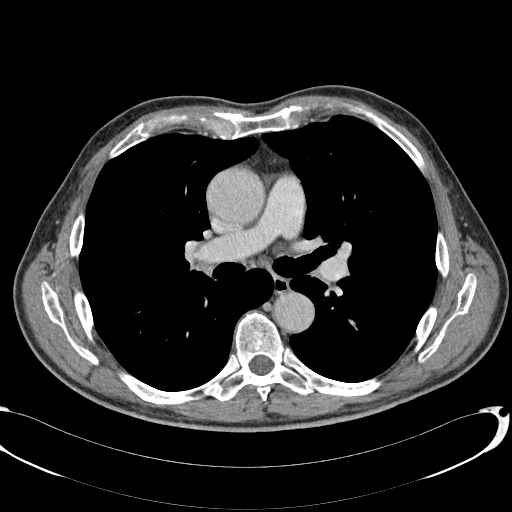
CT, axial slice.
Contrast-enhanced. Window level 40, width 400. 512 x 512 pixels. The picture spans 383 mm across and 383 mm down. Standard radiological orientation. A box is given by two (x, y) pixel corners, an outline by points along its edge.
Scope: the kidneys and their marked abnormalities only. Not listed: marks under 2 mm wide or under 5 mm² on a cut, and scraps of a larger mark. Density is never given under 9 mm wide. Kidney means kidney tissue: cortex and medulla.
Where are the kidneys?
This slice is roughly 17 cm above the level of the kidneys and shows no kidney.
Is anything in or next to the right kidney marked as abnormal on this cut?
No.
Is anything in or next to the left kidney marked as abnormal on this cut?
No.